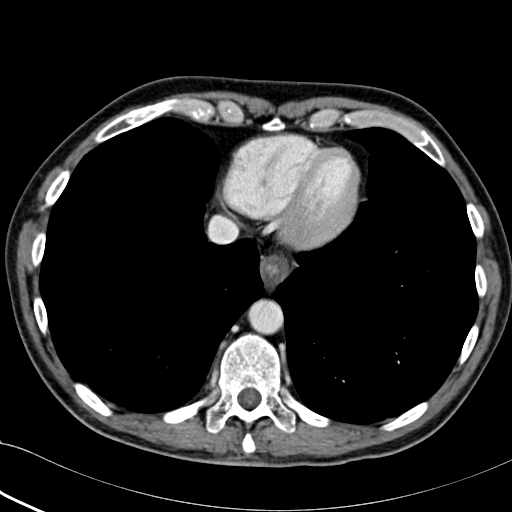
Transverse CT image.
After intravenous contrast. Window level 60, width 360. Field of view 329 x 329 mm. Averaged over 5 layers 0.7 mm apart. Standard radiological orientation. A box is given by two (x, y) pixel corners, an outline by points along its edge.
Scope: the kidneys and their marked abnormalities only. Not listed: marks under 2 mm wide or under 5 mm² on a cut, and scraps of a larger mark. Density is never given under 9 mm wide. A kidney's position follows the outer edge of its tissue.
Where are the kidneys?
This slice is roughly 5 cm above the level of the kidney and shows no kidney.
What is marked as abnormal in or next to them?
None.